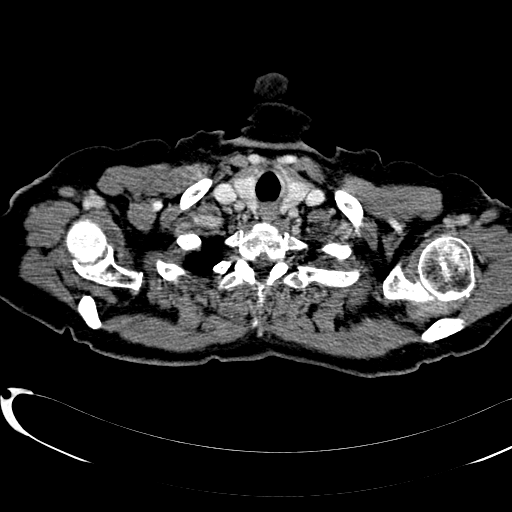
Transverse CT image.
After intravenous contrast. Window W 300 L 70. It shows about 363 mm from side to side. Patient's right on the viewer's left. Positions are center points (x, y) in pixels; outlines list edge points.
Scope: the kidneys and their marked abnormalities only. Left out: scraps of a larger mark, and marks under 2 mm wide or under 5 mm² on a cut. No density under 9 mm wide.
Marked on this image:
This slice is about 25 cm above the level of the kidneys and shows no kidney.